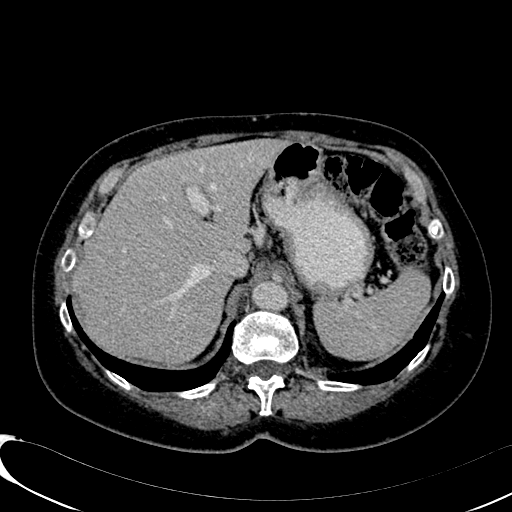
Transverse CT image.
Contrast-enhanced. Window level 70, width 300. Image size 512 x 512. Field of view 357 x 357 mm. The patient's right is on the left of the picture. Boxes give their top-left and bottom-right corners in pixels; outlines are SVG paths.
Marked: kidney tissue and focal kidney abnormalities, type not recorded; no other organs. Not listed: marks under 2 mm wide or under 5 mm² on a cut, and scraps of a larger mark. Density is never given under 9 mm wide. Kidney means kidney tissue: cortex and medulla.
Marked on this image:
This slice is less than 3 cm above the level of the kidneys and shows no kidney.